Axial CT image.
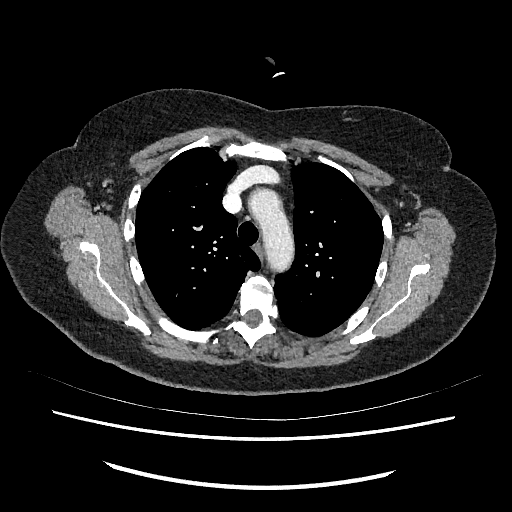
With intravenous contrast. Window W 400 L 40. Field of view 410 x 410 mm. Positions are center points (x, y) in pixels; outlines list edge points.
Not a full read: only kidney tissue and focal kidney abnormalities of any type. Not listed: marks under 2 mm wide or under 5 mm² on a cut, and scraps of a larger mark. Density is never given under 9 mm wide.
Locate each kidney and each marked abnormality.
This slice is about 18 cm above the level of the kidneys and shows no kidney.